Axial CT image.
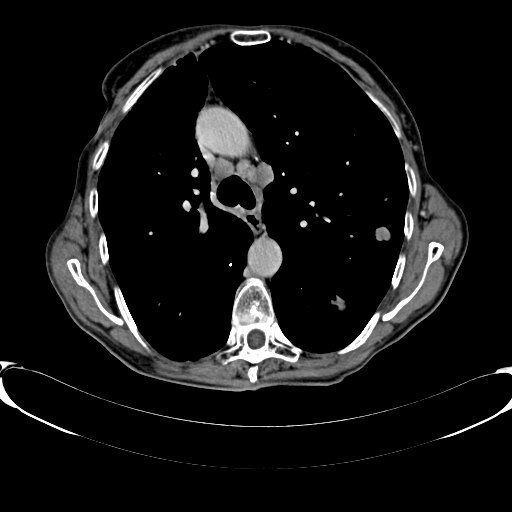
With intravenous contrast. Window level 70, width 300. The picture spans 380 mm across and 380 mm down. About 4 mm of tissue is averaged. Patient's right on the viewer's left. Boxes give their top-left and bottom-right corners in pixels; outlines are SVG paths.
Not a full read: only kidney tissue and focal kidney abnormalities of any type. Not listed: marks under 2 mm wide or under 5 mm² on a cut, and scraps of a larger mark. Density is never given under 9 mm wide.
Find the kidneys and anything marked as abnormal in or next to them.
This slice is about 13 cm above the level of the kidneys and shows no kidney.